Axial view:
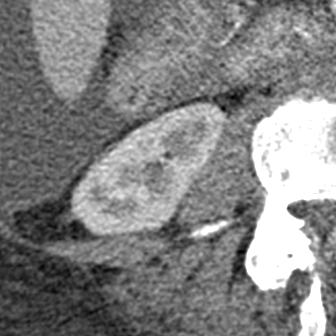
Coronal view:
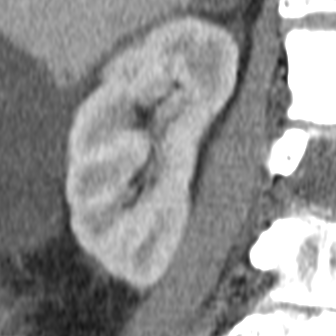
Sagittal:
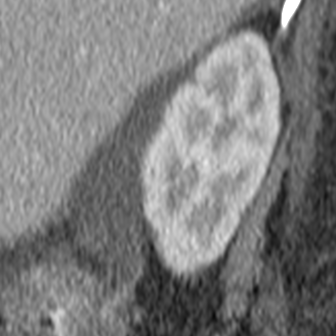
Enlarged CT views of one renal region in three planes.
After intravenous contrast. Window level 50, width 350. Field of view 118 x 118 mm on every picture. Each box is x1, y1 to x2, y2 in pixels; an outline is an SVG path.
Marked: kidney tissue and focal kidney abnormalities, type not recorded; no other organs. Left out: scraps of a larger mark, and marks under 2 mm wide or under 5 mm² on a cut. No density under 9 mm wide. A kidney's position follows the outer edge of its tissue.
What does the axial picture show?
Right kidney tissue: x1=70 y1=99 x2=228 y2=239; the slice crosses its lower third.
The right kidney shows no marked focal abnormality here.
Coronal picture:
The right renal parenchyma is at x1=64 y1=12 x2=242 y2=293.
The right kidney shows no marked focal abnormality here.
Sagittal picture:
Right kidney x1=139 y1=27 x2=282 y2=278.
The right kidney shows no marked focal abnormality here.